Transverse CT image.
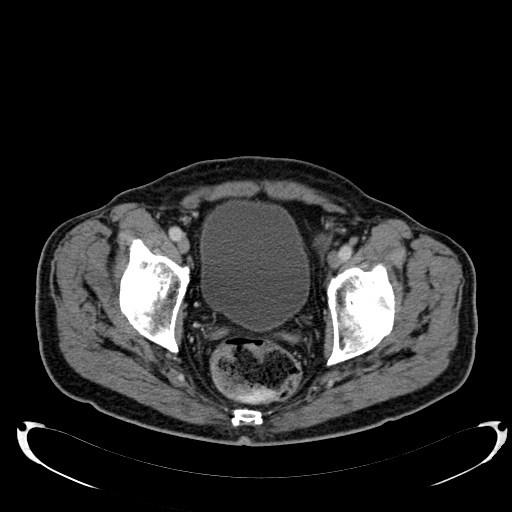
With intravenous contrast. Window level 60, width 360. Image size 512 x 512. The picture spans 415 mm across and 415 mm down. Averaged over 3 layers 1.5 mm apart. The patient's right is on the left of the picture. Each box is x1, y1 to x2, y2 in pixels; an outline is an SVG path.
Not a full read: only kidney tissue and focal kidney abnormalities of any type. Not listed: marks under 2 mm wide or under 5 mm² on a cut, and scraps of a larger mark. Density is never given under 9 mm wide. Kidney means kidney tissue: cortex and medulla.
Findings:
No kidney is on this slice, which lies roughly 14 cm below the level of the kidneys.